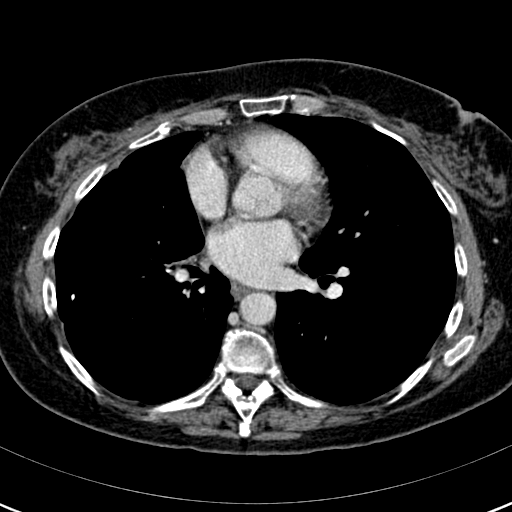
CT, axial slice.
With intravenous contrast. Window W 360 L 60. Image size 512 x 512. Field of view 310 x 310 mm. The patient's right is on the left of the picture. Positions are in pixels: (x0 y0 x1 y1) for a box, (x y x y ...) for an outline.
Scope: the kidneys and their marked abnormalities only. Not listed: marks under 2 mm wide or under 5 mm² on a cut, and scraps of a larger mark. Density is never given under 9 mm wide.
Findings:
This slice is roughly 10 cm above the level of the kidneys and shows no kidney.